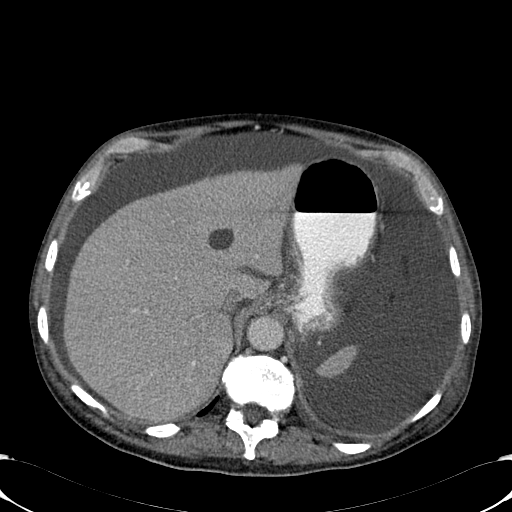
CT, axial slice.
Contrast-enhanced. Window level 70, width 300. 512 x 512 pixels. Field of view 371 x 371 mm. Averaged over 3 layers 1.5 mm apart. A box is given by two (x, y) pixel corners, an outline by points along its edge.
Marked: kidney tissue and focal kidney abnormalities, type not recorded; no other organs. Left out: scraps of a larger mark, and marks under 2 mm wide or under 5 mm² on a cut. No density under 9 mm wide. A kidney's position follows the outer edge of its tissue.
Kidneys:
The slice lies above the level of the kidneys, by about 5 cm; no kidney tissue is cut.